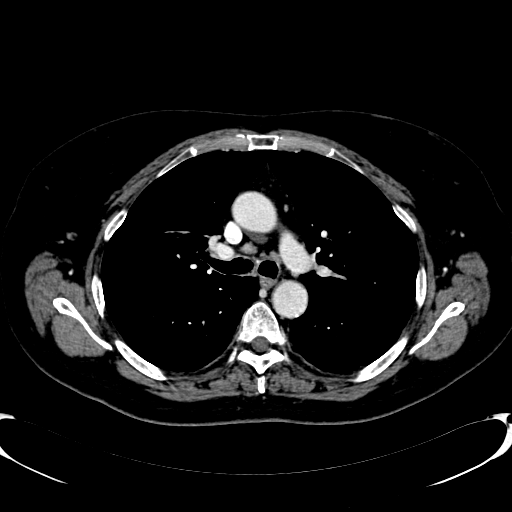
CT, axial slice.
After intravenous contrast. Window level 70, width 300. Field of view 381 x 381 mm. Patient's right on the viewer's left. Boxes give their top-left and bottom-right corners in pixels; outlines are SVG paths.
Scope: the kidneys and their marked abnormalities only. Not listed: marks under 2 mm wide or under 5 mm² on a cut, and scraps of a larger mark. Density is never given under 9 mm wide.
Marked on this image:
The slice lies above the level of the kidney, by roughly 16 cm; no kidney tissue is cut.